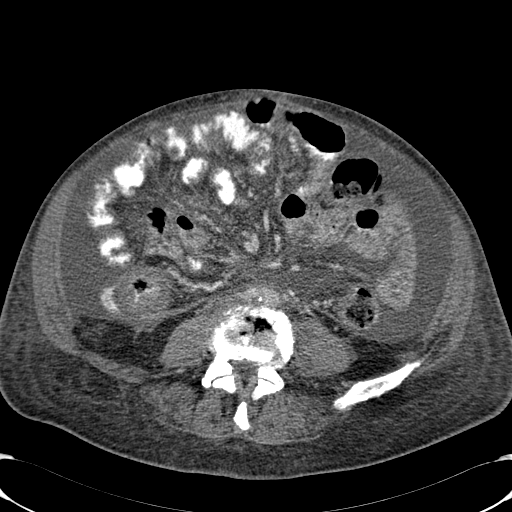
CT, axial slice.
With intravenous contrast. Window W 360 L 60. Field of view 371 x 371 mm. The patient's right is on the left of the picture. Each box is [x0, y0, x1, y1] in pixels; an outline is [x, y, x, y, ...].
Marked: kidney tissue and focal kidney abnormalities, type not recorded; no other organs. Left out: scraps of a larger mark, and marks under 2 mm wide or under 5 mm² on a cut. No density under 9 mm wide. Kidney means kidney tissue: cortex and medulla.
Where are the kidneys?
No kidney is on this slice, which lies less than 3 cm below the level of the kidneys.
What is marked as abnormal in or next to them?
None.